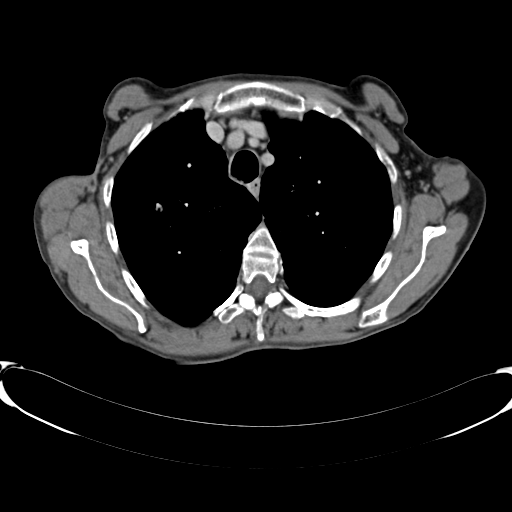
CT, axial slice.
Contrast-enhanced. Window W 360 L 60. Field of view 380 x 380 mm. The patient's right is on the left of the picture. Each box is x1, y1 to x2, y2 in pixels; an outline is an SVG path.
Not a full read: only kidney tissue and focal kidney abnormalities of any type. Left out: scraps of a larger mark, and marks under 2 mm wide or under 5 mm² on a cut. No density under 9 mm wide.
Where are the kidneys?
The slice lies above the level of the kidneys, by roughly 18 cm; no kidney tissue is cut.
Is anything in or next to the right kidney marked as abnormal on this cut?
No.
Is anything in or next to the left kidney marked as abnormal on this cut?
No.